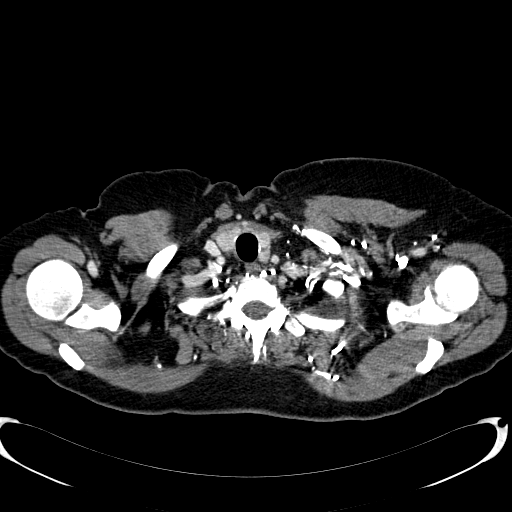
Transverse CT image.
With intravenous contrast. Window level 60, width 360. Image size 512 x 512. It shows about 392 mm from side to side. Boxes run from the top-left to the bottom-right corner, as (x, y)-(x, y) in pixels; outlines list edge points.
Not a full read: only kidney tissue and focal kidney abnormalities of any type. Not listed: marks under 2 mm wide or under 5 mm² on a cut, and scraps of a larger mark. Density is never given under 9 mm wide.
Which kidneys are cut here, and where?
The slice lies above the level of the kidneys, by roughly 28 cm; no kidney tissue is cut.
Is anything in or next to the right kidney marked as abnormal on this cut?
No.
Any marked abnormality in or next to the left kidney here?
No.